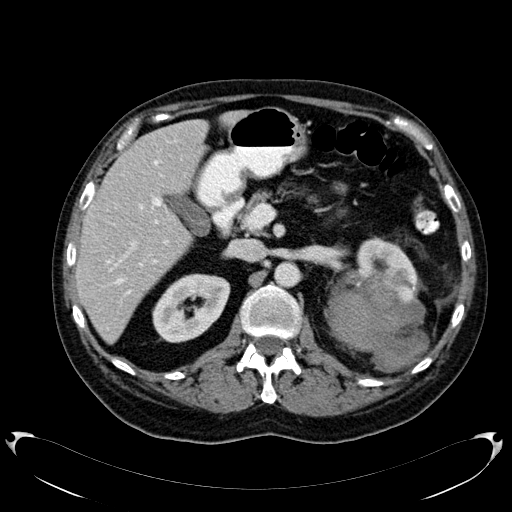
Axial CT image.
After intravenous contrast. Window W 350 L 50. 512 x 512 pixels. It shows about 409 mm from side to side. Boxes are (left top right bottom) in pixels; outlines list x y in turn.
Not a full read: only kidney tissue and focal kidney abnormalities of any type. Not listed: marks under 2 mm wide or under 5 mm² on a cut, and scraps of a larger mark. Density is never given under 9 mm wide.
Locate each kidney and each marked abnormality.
Right kidney (151 272 232 344). Left kidney tissue: outline (371 239 381 239 384 242 398 245 407 255 407 257 411 260 413 267 416 270 418 279 417 301 400 299 400 294 398 290 401 288 409 289 411 287 411 282 401 271 398 272 395 275 391 275 384 271 380 271 374 274 373 276 359 276 357 273 353 273 353 270 358 270 362 269 359 268 358 264 359 248 364 242).
The left kidney has a focal lesion of 9.0 x 7.4 cm, outline (379 271 385 271 392 275 394 275 397 272 402 271 411 281 411 288 400 289 398 291 400 293 400 298 402 300 418 301 424 308 424 320 421 328 423 331 425 331 427 336 427 352 414 363 406 367 408 368 394 372 384 372 382 370 377 369 374 362 374 353 370 349 351 348 345 345 330 329 329 320 326 316 326 311 333 290 336 284 343 277 351 273 358 273 360 276 372 276 373 274); mean about 45 HU, lower than the kidney tissue beside it (about 120 HU).
No focal lesion is recorded in the right kidney on this cut.